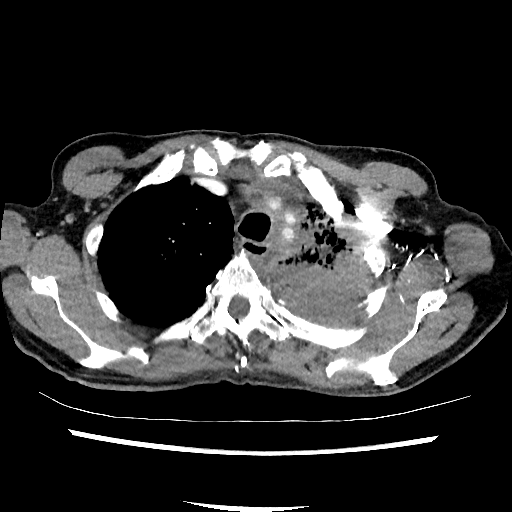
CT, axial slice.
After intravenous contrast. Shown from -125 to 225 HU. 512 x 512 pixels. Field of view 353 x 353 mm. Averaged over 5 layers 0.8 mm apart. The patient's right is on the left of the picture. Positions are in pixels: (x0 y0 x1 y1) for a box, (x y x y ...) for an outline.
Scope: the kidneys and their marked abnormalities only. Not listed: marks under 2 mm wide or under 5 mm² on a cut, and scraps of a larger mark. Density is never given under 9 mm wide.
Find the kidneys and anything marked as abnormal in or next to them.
This slice is roughly 20 cm above the level of the kidneys and shows no kidney.